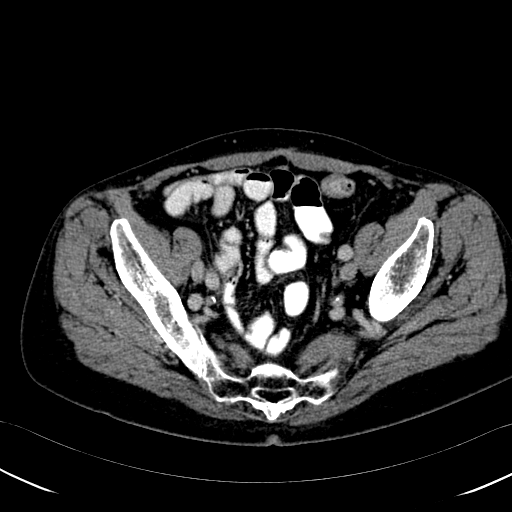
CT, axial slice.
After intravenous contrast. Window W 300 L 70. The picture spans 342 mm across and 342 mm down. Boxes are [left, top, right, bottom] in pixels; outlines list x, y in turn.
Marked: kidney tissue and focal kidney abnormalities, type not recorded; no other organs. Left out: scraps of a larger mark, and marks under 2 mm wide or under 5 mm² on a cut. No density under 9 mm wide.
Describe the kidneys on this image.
This slice is about 9 cm below the level of the kidneys and shows no kidney.